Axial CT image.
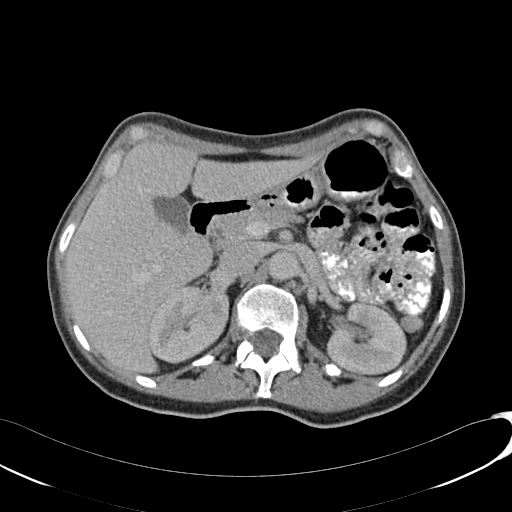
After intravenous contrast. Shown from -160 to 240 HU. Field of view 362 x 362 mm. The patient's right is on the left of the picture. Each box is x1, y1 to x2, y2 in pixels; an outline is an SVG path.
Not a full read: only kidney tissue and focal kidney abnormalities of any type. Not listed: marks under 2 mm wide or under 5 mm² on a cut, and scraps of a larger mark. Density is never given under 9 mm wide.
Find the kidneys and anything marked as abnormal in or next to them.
Right kidney x1=148 y1=283 x2=231 y2=365. The left renal parenchyma is at x1=324 y1=301 x2=409 y2=376; the slice crosses its middle third.
No lesion is recorded in either kidney on this cut.